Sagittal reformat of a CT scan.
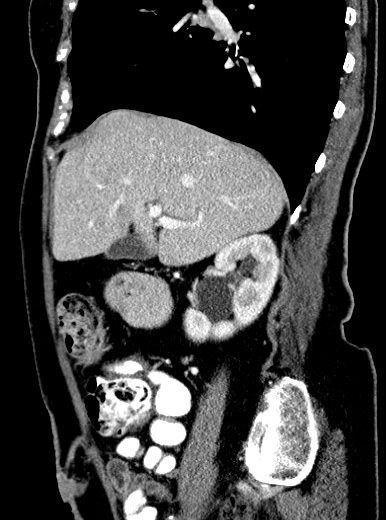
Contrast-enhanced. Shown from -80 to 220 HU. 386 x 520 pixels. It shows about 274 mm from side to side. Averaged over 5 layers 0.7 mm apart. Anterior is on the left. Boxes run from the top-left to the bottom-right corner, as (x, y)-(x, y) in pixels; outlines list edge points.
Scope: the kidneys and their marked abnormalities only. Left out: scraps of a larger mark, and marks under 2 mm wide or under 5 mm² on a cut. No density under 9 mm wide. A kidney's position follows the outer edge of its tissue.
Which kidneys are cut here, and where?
Right kidney (183, 231)-(282, 343).
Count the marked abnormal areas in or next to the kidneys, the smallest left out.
None.
No abnormality is recorded in the right kidney on this cut.